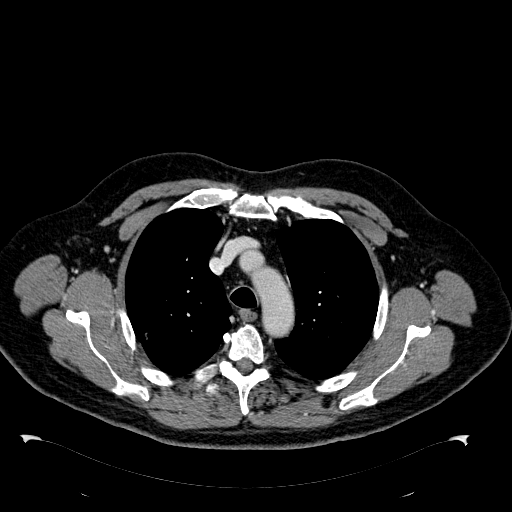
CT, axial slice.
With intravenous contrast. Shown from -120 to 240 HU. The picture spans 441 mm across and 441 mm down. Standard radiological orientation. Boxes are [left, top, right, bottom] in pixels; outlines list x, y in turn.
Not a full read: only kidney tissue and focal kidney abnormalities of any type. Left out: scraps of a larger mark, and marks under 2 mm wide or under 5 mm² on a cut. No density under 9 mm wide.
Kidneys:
The slice lies above the level of the kidneys, by about 18 cm; no kidney tissue is cut.